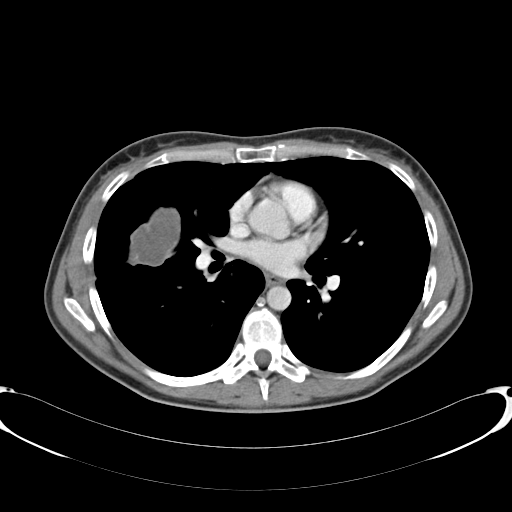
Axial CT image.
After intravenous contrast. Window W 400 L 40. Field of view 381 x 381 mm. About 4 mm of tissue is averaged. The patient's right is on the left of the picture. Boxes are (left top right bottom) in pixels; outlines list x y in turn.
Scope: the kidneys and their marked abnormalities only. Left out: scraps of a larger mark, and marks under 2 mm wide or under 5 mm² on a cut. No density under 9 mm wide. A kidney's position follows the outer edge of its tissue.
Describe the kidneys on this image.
The slice lies above the level of the kidneys, by about 12 cm; no kidney tissue is cut.